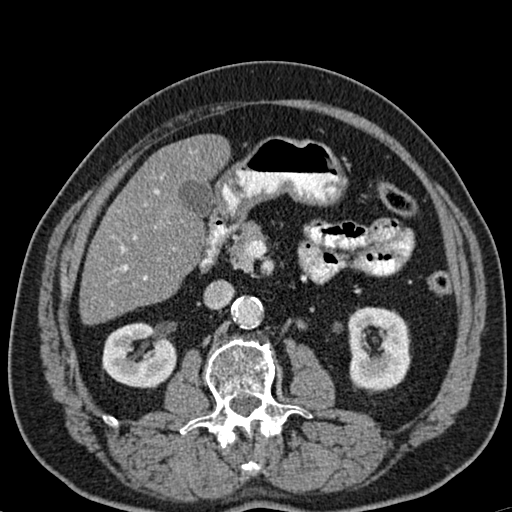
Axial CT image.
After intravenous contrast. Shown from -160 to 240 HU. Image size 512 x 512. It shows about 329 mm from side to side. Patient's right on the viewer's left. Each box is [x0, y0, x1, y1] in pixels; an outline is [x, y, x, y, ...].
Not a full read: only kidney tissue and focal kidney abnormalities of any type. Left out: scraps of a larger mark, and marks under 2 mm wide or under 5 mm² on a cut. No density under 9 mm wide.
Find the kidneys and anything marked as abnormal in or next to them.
The right renal parenchyma is at [101, 322, 178, 389]. The left renal parenchyma is at [346, 305, 411, 391].
No focal abnormality is marked in either kidney on this image.